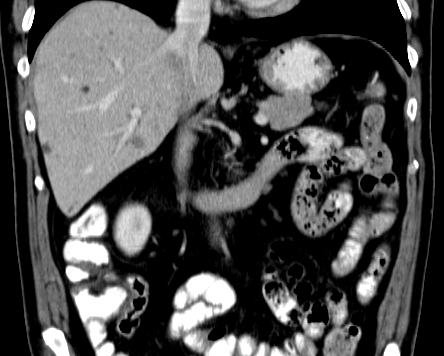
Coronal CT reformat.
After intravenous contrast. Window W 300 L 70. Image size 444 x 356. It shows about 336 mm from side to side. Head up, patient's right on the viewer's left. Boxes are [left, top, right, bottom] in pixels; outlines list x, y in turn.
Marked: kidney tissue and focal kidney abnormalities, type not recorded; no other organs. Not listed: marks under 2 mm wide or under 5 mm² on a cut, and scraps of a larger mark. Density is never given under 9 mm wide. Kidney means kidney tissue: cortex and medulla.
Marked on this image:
The right renal parenchyma is at [113, 203, 153, 258]. The left kidney is not seen on this cut.
No focal abnormality is marked in the right kidney on this image.